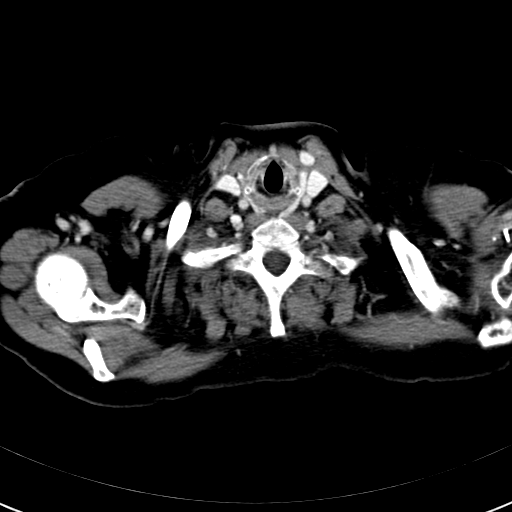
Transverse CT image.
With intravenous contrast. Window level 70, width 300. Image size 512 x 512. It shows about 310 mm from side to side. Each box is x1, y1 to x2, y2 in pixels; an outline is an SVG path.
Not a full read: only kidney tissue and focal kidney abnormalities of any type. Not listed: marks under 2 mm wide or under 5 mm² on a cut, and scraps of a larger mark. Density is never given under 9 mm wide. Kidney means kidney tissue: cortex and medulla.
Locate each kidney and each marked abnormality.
No kidney is on this slice, which lies about 25 cm above the level of the kidneys.